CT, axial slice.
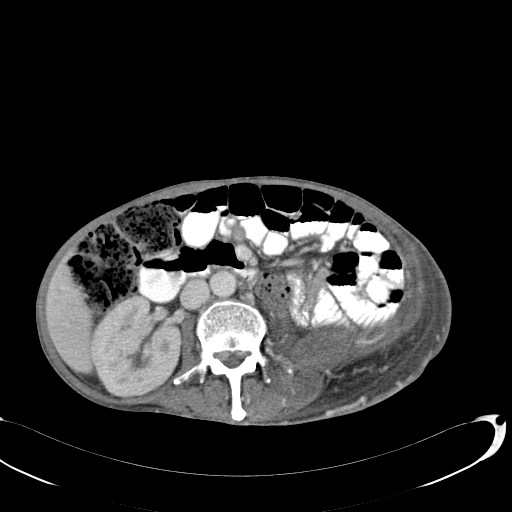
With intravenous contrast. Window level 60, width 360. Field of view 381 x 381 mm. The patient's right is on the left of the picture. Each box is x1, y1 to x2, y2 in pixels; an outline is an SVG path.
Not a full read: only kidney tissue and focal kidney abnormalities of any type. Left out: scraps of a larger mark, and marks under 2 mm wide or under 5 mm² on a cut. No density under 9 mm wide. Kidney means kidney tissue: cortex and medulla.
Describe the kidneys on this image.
Right kidney tissue: outline M133 297H140L147 300L150 308L148 317L144 321L142 329L145 341L139 350V353L133 357L134 364L137 367H141L146 364L148 359V351L151 350L154 346L155 336L161 329L165 327L173 326L178 328L179 335L181 336L180 349L177 365L170 377L163 384L156 389L141 395L120 397L116 396L108 390L101 380L93 359L92 342L94 334L102 321L119 305Z, at the level of its mid portion. The left renal fossa holds no kidney.
The right kidney shows no marked lesion here.